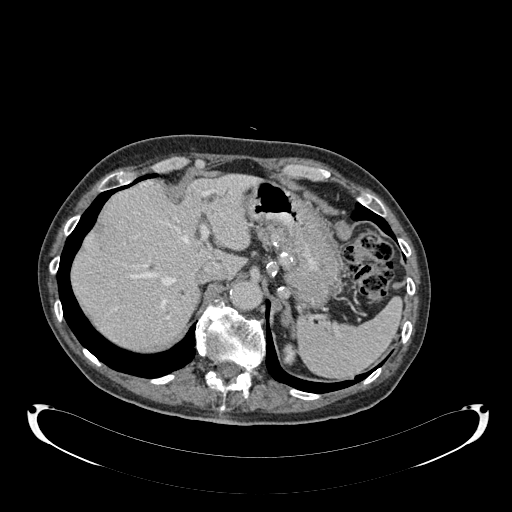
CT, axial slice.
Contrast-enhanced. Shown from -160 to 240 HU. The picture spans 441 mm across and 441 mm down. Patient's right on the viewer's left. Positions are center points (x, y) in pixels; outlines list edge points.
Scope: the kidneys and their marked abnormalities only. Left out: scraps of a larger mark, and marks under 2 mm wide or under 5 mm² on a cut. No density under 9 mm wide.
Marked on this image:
No right kidney on this image. Left kidney tissue: outline (288, 344) (294, 346) (296, 352) (295, 361) (293, 365) (286, 365) (283, 362) (282, 359) (283, 348) (284, 346), cut through its upper pole.
The left kidney shows no marked focal abnormality here.